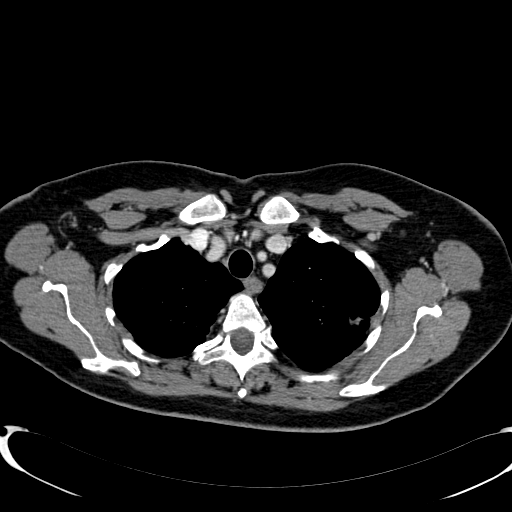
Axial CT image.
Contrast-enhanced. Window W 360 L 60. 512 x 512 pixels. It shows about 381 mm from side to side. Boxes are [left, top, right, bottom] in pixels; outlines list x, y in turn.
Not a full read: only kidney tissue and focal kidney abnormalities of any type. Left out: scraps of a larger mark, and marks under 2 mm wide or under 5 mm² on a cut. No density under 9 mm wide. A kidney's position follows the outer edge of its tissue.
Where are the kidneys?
The slice lies above the level of the kidneys, by roughly 22 cm; no kidney tissue is cut.
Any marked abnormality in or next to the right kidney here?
No.
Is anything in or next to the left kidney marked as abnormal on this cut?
No.